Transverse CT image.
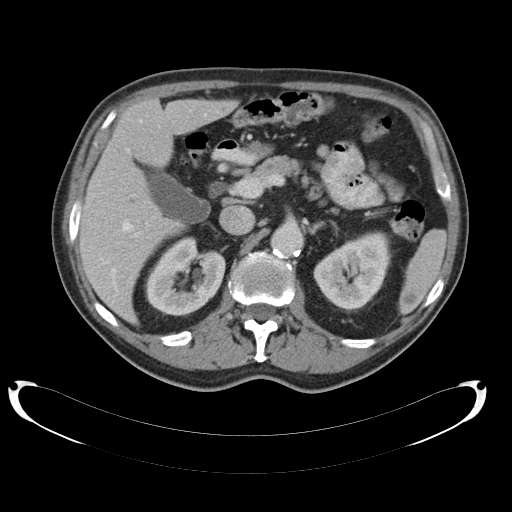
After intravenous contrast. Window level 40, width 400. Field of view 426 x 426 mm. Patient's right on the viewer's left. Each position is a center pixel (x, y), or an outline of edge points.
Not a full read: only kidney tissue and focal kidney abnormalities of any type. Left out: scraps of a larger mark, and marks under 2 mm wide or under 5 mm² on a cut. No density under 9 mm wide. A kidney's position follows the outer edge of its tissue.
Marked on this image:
Right kidney tissue: outline (184, 239) (195, 240) (196, 258) (190, 263) (187, 268) (180, 271) (177, 274) (173, 284) (178, 291) (194, 292) (199, 288) (204, 280) (205, 274) (203, 272) (202, 262) (207, 254) (211, 252) (217, 252) (224, 257) (226, 269) (220, 287) (205, 305) (197, 311) (187, 315) (169, 315) (157, 309) (149, 302) (146, 294) (146, 282) (157, 262) (162, 256) (168, 250). Left kidney tissue: outline (370, 234) (384, 236) (388, 243) (389, 264) (383, 283) (381, 287) (371, 297) (370, 300) (366, 304) (362, 305) (360, 308) (349, 310) (339, 307) (332, 302) (321, 290) (316, 279) (314, 278) (314, 270) (324, 258) (334, 251) (364, 235).
No abnormality is recorded in the right kidney on this cut.